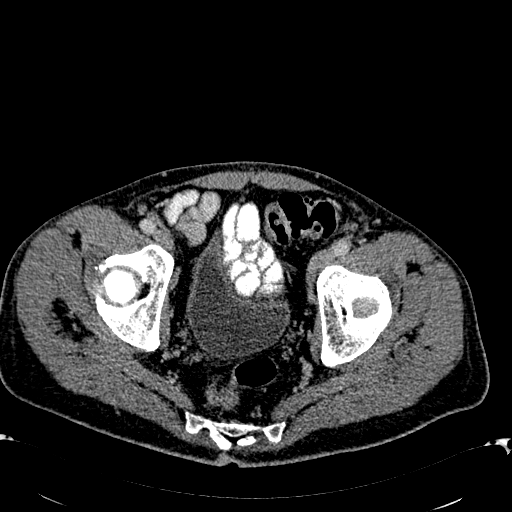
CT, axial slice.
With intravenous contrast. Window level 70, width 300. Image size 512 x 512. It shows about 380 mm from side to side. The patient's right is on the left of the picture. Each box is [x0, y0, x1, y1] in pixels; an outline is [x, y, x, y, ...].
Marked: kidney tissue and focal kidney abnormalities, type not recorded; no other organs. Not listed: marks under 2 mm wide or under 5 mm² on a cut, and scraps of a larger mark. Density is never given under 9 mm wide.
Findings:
No kidney is on this slice, which lies roughly 8 cm below the level of the kidneys.